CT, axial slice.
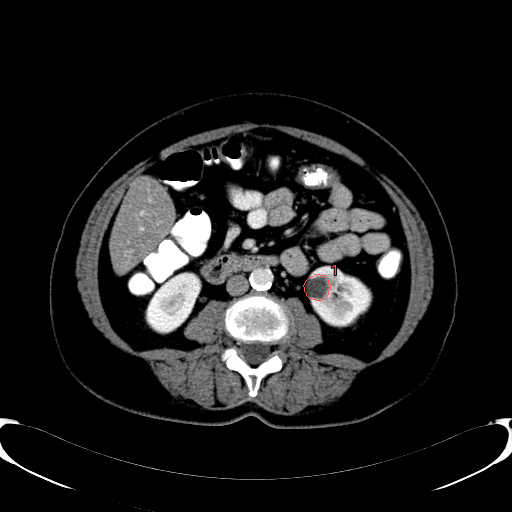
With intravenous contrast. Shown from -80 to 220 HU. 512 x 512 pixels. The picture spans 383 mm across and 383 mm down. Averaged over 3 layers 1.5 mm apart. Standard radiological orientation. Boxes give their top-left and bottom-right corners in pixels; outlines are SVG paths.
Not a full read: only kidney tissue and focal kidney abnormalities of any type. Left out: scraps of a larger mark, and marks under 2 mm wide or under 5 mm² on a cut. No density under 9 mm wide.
Right kidney tissue: outline M183 272H192L201 280V289L196 303L187 320L178 328L169 333H158L154 331L147 323L146 311L148 306L154 294L162 285L174 276Z, at the level of its lower pole. Left kidney tissue: outline M321 266L338 267L345 274L351 275L361 280L371 291V305L365 313L361 314L356 319L355 322L348 326L336 327L328 325L320 318L312 307V304L309 298L313 297L317 299H321L326 296L327 291L329 289L327 281L324 277L316 276L314 278L308 279L313 271Z; the slice crosses its lower pole.
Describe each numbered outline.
1. Abnormality of the left kidney, medial part, 18 by 18 mm, average density 15 HU, hypodense to the adjacent parenchyma (140 HU).